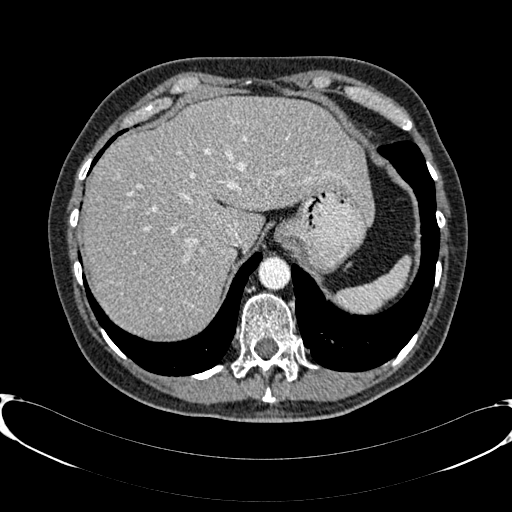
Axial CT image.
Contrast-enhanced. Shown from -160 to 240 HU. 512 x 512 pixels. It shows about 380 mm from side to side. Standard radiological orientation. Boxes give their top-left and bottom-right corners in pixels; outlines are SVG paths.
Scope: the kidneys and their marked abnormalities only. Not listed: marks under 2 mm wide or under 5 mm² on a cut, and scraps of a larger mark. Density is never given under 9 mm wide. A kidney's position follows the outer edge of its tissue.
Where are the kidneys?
No kidney is on this slice, which lies about 5 cm above the level of the kidneys.
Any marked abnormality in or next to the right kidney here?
No.
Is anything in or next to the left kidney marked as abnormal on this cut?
No.